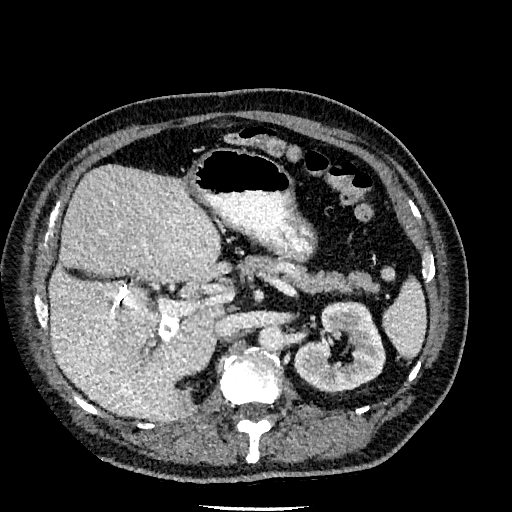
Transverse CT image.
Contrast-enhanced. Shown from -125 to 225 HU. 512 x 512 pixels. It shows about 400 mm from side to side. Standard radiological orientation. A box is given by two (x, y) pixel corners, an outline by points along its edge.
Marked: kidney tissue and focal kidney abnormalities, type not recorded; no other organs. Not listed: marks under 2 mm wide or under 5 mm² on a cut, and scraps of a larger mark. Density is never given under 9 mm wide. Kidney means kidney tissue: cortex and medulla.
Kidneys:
There is no right kidney. The left renal parenchyma is at (293, 300)-(387, 393).
The left kidney shows no marked abnormality here.